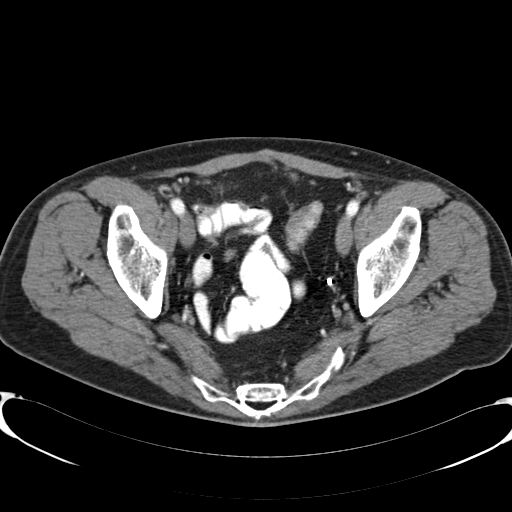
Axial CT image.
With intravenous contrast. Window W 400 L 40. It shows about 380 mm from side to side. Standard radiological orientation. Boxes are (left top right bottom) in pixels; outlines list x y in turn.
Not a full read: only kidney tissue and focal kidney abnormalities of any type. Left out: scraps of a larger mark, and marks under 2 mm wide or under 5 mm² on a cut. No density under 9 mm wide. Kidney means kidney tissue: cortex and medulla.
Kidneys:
This slice is roughly 15 cm below the level of the kidneys and shows no kidney.